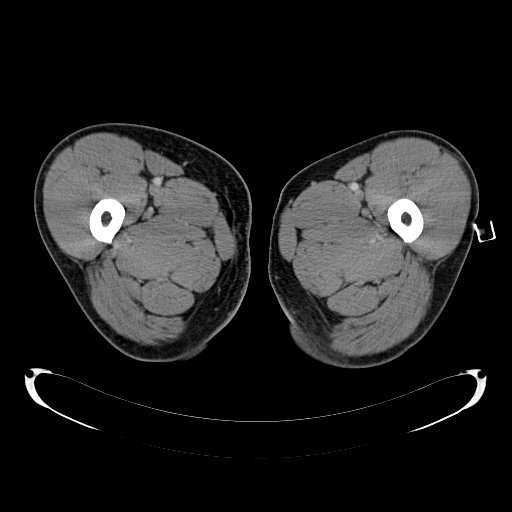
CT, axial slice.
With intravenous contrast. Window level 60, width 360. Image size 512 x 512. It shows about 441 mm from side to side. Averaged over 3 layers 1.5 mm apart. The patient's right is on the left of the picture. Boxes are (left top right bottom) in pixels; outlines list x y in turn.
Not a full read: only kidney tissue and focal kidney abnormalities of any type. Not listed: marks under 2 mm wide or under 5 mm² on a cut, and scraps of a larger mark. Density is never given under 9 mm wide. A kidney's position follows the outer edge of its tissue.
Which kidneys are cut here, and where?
No kidney is on this slice, which lies roughly 27 cm below the level of the kidneys.
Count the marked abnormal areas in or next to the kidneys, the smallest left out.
None.